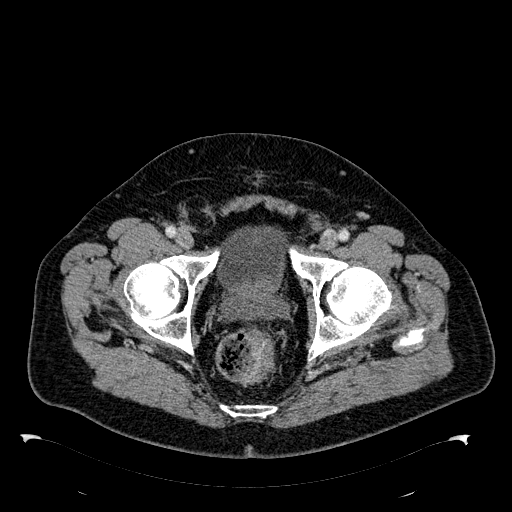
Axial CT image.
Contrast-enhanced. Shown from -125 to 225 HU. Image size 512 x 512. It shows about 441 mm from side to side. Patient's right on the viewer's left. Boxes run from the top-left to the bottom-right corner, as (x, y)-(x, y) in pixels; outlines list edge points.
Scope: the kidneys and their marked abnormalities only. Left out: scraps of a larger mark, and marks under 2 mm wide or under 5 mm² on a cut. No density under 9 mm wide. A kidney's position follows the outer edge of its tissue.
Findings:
No kidney is on this slice, which lies about 18 cm below the level of the kidneys.